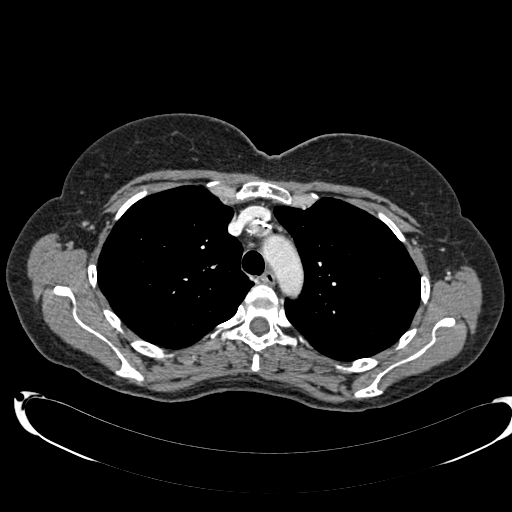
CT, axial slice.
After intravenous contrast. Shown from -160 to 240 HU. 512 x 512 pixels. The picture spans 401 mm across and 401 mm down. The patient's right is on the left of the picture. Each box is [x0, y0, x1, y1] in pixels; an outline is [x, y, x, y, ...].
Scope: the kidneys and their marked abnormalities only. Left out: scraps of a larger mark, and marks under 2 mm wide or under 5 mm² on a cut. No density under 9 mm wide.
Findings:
This slice is about 21 cm above the level of the kidneys and shows no kidney.